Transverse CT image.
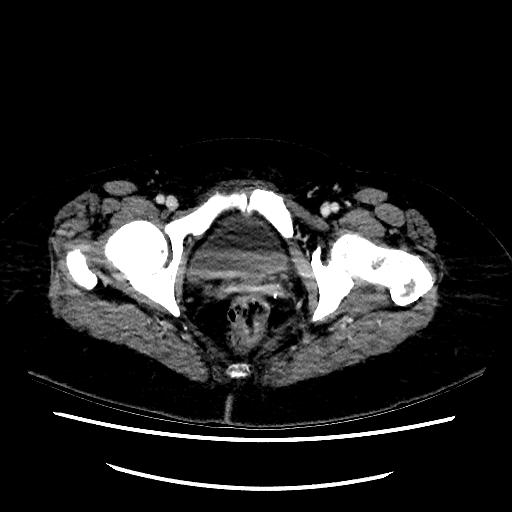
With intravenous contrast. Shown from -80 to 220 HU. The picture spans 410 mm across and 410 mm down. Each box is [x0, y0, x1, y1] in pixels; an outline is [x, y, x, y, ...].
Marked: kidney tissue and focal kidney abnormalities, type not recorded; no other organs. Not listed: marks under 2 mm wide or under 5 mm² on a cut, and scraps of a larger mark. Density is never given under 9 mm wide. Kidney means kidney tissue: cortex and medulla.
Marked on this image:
This slice is roughly 14 cm below the level of the kidneys and shows no kidney.